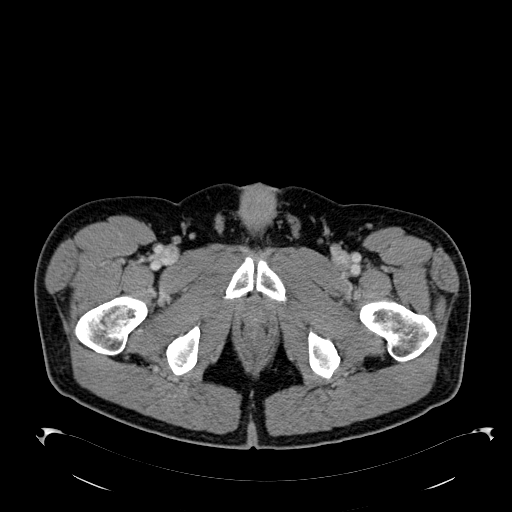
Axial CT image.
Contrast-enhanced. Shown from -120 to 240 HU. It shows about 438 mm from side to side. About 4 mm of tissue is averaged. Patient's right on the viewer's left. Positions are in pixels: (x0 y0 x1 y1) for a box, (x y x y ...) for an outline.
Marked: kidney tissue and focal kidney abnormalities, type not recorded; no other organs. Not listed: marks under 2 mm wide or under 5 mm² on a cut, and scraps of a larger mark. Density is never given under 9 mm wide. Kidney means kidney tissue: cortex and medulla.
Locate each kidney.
No kidney is on this slice, which lies roughly 20 cm below the level of the kidneys.
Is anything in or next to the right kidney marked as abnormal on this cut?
No.
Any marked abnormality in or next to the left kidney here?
No.